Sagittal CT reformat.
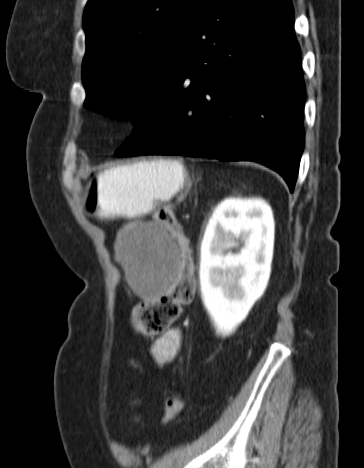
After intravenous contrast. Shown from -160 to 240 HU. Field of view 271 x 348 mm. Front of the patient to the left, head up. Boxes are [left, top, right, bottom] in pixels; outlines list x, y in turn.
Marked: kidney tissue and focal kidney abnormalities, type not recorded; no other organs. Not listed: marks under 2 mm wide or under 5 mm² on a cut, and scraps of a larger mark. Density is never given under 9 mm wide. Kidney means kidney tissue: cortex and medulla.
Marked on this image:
Left kidney tissue: [197, 195, 277, 337].
The left kidney shows no marked focal lesion here.